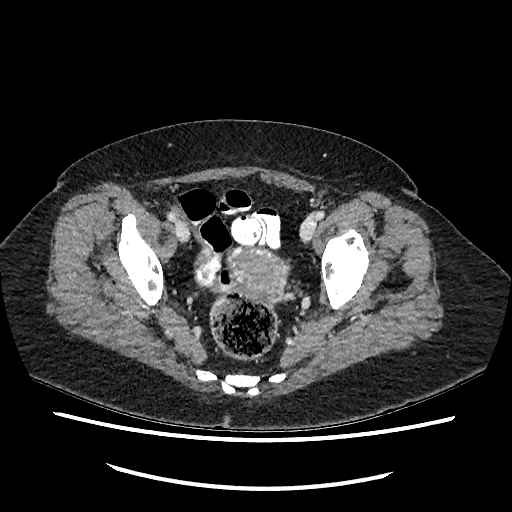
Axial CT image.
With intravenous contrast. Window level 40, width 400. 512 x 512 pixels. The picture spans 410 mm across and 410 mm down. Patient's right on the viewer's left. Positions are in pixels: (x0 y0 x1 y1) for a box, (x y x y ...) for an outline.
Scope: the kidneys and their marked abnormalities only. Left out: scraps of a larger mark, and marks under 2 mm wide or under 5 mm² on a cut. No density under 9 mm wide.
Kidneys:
This slice is roughly 9 cm below the level of the kidneys and shows no kidney.